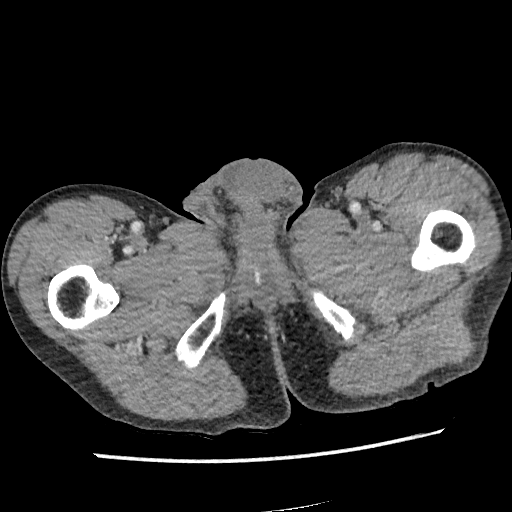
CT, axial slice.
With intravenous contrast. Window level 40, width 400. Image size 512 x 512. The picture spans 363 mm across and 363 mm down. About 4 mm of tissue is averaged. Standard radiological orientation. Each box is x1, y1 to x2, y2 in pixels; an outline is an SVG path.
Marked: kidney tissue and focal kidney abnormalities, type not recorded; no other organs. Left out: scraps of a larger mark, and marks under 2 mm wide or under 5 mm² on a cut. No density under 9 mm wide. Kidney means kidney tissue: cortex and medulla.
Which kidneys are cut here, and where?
This slice is about 22 cm below the level of the kidneys and shows no kidney.
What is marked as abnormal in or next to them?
None.